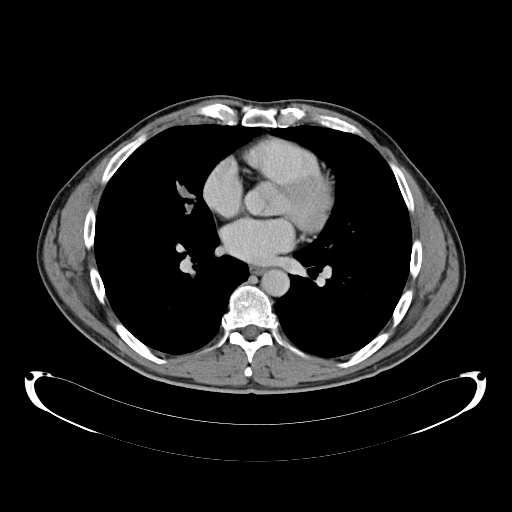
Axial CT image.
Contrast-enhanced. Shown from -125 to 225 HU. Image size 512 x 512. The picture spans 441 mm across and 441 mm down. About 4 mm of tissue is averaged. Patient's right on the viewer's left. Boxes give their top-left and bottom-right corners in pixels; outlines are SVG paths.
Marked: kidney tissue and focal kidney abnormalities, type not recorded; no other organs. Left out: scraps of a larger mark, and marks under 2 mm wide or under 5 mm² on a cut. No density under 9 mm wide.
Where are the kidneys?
This slice is about 13 cm above the level of the kidneys and shows no kidney.
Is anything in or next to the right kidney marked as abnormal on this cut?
No.
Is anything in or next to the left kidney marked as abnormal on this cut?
No.